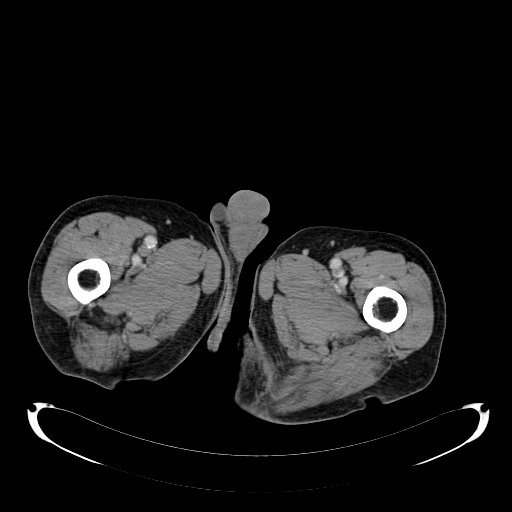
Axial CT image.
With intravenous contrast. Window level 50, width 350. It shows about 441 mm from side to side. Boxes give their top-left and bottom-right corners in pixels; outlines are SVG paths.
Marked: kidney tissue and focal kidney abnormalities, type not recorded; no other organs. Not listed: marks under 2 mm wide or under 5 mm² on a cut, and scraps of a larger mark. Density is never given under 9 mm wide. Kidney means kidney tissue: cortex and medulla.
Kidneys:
The slice lies below the level of the kidneys, by roughly 23 cm; no kidney tissue is cut.